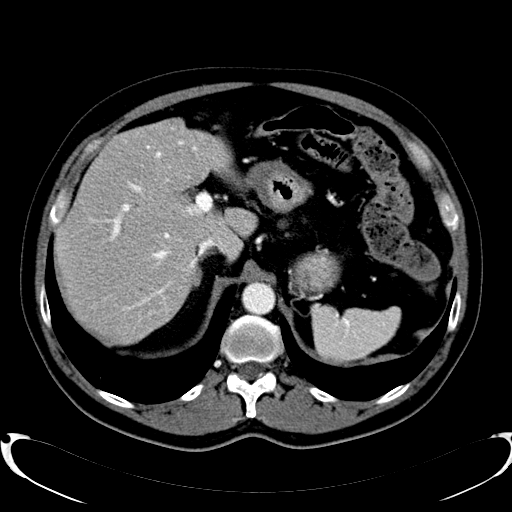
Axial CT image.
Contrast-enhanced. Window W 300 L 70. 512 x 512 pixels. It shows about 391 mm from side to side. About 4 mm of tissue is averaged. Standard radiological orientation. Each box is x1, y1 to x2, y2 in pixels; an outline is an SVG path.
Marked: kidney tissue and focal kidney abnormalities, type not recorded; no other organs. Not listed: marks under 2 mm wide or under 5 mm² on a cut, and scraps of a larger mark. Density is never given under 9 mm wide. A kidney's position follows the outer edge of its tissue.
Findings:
This slice is about 3 cm above the level of the kidney and shows no kidney.